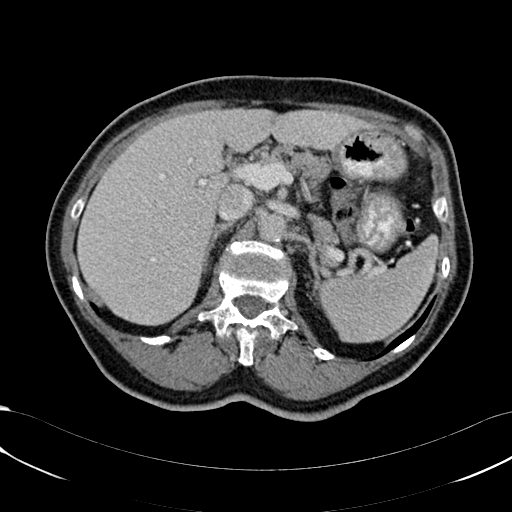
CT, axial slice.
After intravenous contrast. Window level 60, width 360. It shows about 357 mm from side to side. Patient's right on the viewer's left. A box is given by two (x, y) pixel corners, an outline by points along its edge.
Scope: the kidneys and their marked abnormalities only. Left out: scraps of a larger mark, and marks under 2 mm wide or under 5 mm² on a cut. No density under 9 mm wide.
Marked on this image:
This slice is less than 3 cm above the level of the kidneys and shows no kidney.